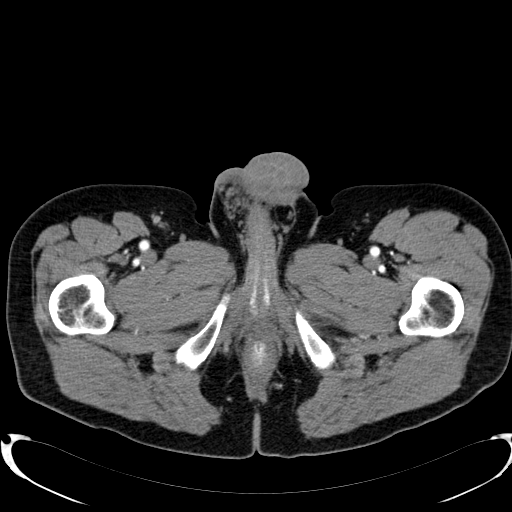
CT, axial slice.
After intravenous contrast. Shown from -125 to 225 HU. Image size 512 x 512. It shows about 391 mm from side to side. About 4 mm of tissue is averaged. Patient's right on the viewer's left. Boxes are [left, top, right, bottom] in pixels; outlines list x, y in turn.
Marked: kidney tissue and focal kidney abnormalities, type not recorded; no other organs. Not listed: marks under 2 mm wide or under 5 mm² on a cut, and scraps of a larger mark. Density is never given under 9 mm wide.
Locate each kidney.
No kidney is on this slice, which lies roughly 23 cm below the level of the kidney.
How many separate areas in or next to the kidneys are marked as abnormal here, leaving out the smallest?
None.